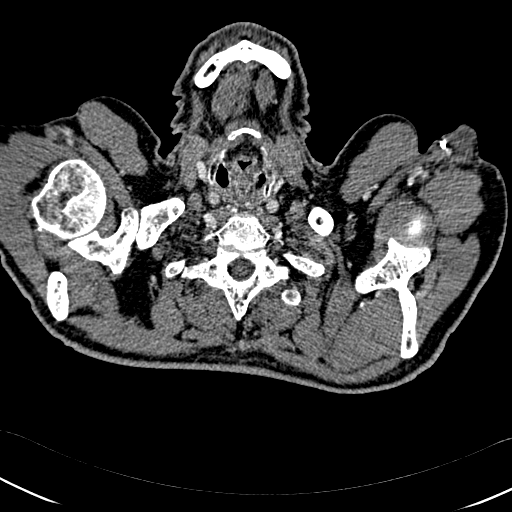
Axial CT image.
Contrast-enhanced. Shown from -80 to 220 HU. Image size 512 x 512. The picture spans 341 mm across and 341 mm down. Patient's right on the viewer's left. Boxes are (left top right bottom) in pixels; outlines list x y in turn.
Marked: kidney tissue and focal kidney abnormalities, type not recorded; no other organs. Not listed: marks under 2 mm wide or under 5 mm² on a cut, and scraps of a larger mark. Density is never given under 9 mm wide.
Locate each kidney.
The slice lies above the level of the kidneys, by roughly 27 cm; no kidney tissue is cut.
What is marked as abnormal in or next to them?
None.